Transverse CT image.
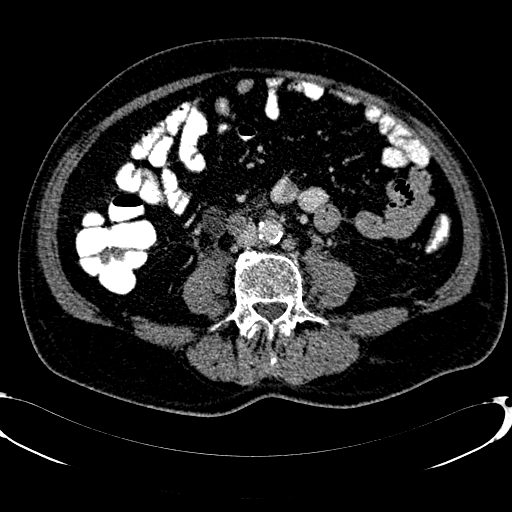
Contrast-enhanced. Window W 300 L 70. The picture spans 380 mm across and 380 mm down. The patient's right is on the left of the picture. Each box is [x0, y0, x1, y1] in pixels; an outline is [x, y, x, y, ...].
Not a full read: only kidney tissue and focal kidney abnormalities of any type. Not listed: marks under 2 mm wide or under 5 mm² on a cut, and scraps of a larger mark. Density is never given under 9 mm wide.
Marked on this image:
No kidney is on this slice, which lies less than 3 cm below the level of the kidneys.